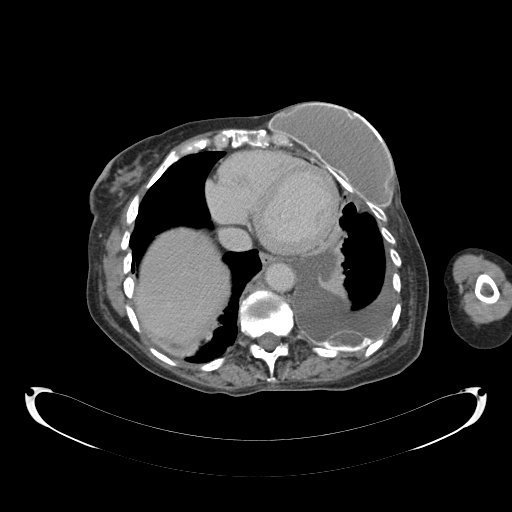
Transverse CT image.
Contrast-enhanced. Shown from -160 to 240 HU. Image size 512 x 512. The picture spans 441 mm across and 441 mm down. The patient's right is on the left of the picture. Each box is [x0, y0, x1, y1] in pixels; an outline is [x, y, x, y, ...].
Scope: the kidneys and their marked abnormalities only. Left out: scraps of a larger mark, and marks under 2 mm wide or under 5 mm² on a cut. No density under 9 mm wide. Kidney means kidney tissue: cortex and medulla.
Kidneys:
The slice lies above the level of the kidneys, by roughly 3 cm; no kidney tissue is cut.